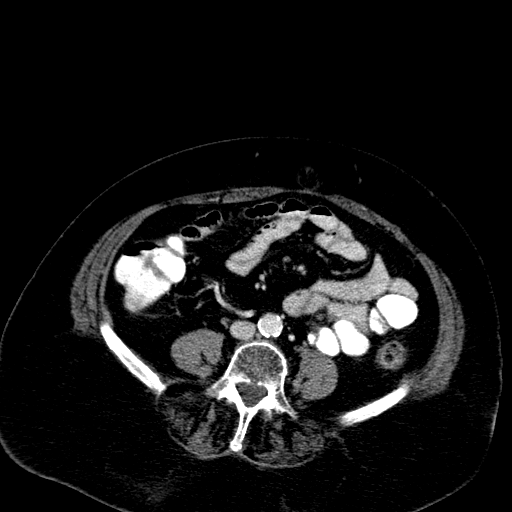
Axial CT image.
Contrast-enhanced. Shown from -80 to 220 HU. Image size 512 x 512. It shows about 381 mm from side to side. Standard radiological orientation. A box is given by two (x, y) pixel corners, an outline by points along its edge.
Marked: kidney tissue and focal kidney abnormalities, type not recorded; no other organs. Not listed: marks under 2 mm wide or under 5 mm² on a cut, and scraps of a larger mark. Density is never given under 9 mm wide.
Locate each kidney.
No kidney is on this slice, which lies less than 3 cm below the level of the kidneys.
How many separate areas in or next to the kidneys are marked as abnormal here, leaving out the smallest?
None.